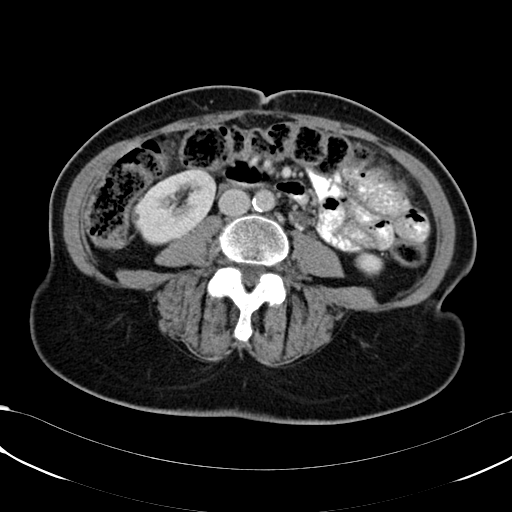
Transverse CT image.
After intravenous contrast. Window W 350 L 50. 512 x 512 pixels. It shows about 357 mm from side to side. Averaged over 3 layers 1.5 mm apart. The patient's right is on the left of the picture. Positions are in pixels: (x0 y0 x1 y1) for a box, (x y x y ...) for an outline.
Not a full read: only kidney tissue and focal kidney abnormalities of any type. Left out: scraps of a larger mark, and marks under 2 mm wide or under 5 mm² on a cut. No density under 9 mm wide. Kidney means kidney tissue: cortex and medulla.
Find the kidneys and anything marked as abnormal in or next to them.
Right kidney tissue: (132 167 218 244), at the level of its lower pole. Left kidney tissue: (354 252 385 276); the slice crosses its lower pole.
Focal lesion of the right kidney, lateral part, 6 by 5 mm, at (130 212 140 223).
No focal abnormality is marked in the left kidney on this image.